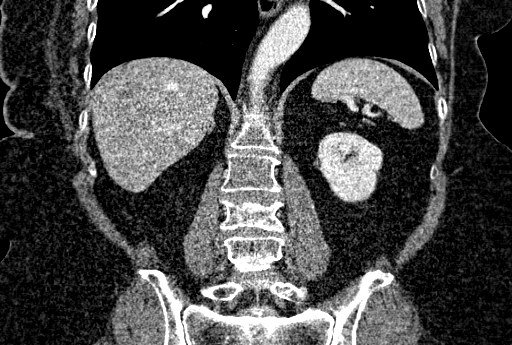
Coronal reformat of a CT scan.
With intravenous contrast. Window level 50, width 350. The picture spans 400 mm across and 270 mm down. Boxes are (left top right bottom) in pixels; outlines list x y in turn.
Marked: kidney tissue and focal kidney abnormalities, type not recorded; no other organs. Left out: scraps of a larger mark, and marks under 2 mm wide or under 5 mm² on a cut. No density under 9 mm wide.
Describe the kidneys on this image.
No right kidney on this image. Left kidney tissue: (315 130 385 204).
0.8 x 0.6 cm abnormality of the left kidney, medial part, at (314 157 323 169).